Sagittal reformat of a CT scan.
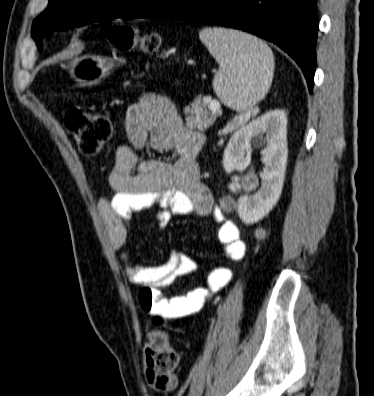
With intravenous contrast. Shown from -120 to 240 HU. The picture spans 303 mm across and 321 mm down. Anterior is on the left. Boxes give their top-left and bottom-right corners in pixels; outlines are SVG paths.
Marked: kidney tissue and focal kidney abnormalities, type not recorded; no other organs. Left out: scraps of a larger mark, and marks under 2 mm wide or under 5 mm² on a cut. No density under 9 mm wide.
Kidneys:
Left kidney tissue: outline M272 109H282L287 113V165L286 173L284 175L282 192L275 207L265 218H263L260 222L254 224H246L241 222L236 208L238 206V200L240 196L244 194H253L261 187V172L263 167L262 150L265 148L266 144L260 142L258 139H256L252 144L248 146L244 161L231 174H226L224 172V152L231 137L239 128L246 124H249L252 120H255Z.
| Finding and side | Description | Size on this cut | Attenuation | Position |
|---|---|---|---|---|
| lesion in the left renal pelvis | - | 15 by 12 mm | about 60 HU inside, darker than the nearby kidney tissue (about 85 HU) | x1=240 y1=175 x2=258 y2=193 |